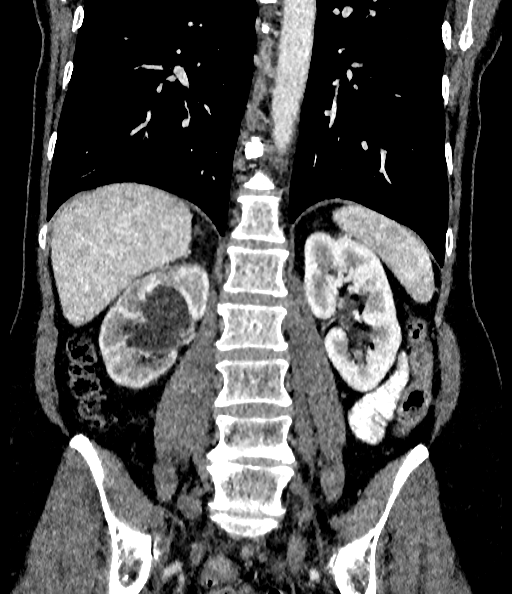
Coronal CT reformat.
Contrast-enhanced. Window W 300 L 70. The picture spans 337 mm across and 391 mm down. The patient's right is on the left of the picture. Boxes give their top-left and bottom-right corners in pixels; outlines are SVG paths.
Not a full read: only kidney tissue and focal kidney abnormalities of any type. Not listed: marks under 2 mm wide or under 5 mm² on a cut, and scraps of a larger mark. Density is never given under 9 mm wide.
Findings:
Right kidney tissue: outline M184 267H199L207 274L210 289L208 292L207 306L204 313L201 316L195 317L191 313L190 306L176 286L172 284L160 286L147 298L141 309V315L138 320L136 322H132L126 329V330L132 334V337L129 340V346L131 348L132 356L142 363L145 361L147 353L152 356H159L163 351L166 350L176 351L178 354L176 362L166 375L145 388L135 390L120 386L109 376L105 361L102 356V351L99 345V334L102 330L103 321L106 315L122 296L123 293L129 289L134 283L140 280L142 277L154 273L172 274L180 268Z. Left kidney tissue: outline M317 232H323L333 237L335 240L348 238L368 248L380 260L384 268L386 277L389 281L393 301L395 303V308L397 310V318L401 328V345L395 361L390 367L387 374L381 379L380 383L370 391L359 392L348 386L334 367L326 351L325 346V339L327 335L334 329H342L348 339V349L350 352H360L364 357L365 355L366 348L371 349L373 347L371 327L366 323L364 315L366 309L365 298L361 293L356 292L355 289L348 284L346 277L345 276L342 281H339V287L337 289L339 291V297L337 299V311L334 316L330 319H319L314 314L308 303L307 294L304 288L305 245L309 237Z.
No focal lesion is recorded in either kidney on this cut.